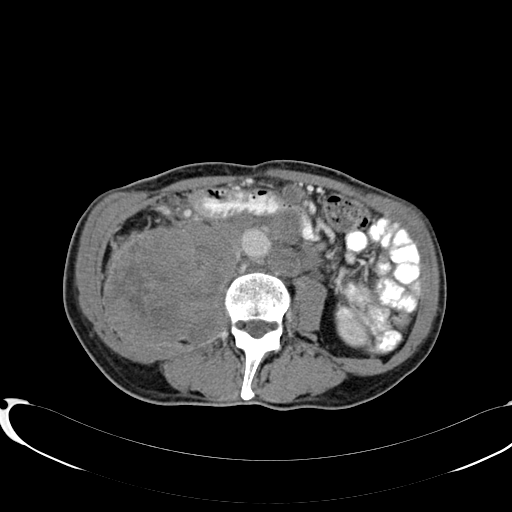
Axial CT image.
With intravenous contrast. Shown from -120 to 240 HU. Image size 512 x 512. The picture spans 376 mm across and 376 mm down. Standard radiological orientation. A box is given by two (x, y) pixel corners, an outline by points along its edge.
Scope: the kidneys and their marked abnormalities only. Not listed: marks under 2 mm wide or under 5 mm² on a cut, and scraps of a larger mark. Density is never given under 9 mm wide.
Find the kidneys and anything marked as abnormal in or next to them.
No right kidney on this image. The left renal parenchyma is at (337, 308)-(369, 347); the slice crosses its lower pole.
No focal abnormality is marked in the left kidney on this image.